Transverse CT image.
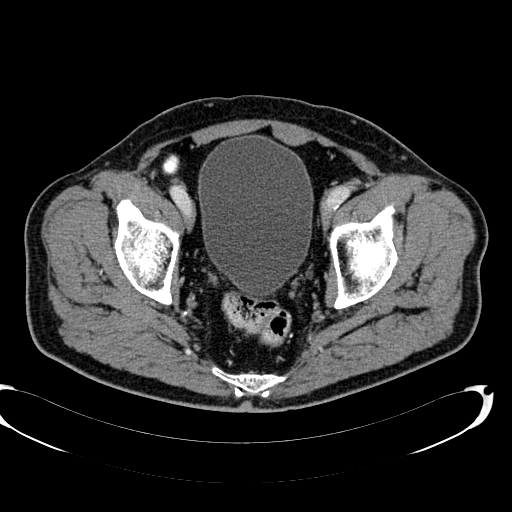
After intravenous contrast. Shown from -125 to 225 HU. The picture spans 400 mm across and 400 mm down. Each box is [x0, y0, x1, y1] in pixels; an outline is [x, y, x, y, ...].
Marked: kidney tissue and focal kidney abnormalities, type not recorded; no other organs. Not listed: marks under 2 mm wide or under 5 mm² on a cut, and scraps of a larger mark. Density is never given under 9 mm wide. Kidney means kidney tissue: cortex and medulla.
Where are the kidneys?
This slice is roughly 14 cm below the level of the kidney and shows no kidney.
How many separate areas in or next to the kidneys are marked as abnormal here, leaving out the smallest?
None.